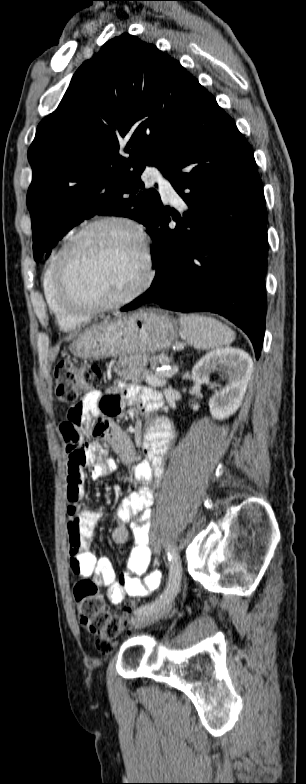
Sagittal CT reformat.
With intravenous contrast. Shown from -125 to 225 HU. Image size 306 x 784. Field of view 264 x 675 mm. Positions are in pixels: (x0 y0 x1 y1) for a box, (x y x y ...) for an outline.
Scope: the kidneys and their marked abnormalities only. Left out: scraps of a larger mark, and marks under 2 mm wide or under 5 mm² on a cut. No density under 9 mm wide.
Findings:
Left kidney (190 345 256 422).
No focal abnormality is marked in the left kidney on this image.